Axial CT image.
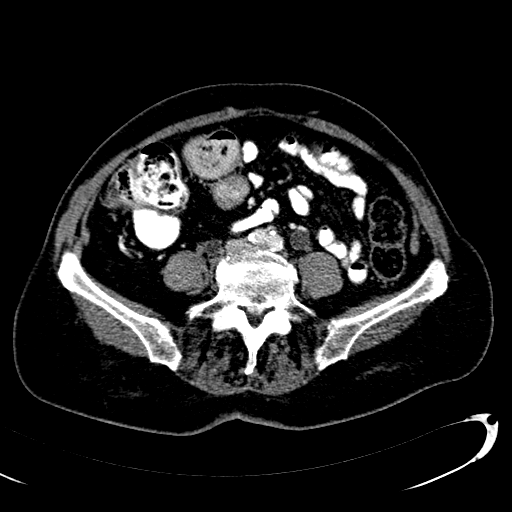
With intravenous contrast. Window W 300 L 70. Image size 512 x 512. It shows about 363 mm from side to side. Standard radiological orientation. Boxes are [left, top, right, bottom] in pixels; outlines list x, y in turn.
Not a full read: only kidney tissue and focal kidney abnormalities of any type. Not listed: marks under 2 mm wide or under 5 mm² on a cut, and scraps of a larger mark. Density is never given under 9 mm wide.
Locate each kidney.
No kidney is on this slice, which lies less than 3 cm below the level of the kidneys.
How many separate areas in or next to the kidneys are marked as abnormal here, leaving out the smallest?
None.